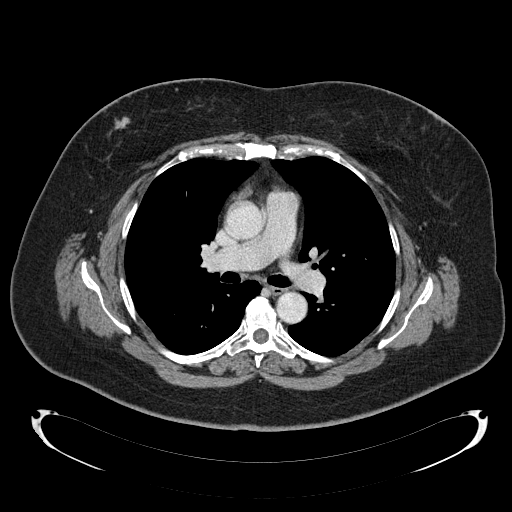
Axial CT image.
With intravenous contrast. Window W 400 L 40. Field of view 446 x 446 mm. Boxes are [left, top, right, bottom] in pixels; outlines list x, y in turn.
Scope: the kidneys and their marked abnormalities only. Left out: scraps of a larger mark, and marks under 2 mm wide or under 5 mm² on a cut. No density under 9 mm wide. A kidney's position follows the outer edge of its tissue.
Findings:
This slice is roughly 16 cm above the level of the kidneys and shows no kidney.